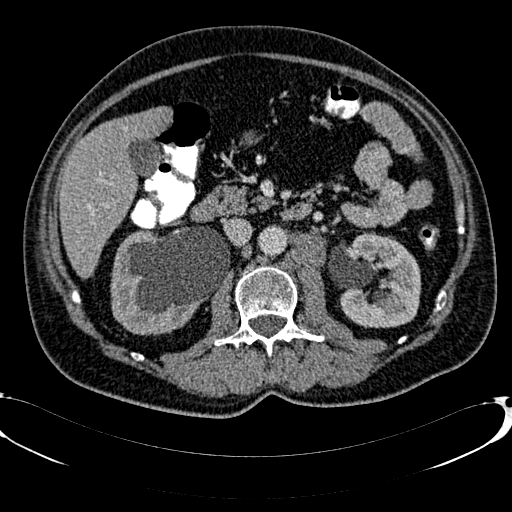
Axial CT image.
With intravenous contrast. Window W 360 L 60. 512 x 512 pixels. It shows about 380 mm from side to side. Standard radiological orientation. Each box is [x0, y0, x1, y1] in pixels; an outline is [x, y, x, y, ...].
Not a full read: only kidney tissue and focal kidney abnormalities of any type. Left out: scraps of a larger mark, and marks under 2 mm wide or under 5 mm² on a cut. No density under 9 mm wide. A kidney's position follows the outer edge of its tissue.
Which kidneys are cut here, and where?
Right kidney [108, 228, 198, 337], at the level of its interpolar region. The left renal parenchyma is at [339, 232, 422, 329]; the slice crosses its interpolar region.
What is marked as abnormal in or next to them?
The left kidney shows no marked focal lesion here.